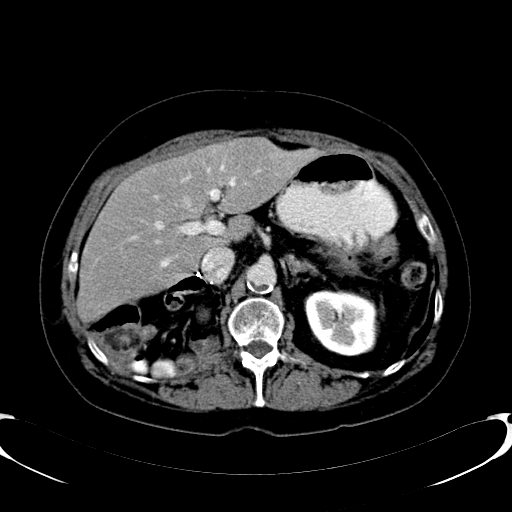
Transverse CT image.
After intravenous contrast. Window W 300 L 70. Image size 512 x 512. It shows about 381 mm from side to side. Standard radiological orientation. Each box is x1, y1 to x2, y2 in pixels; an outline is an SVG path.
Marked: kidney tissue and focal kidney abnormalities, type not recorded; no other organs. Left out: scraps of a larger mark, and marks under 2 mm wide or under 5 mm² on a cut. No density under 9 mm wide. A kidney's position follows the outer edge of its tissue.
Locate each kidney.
No right kidney on this image. The left renal parenchyma is at x1=304 y1=290 x2=378 y2=357, cut through its upper pole.
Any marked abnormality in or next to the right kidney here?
No.
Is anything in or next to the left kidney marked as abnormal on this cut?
No. No focal abnormality is marked in the left kidney on this image.